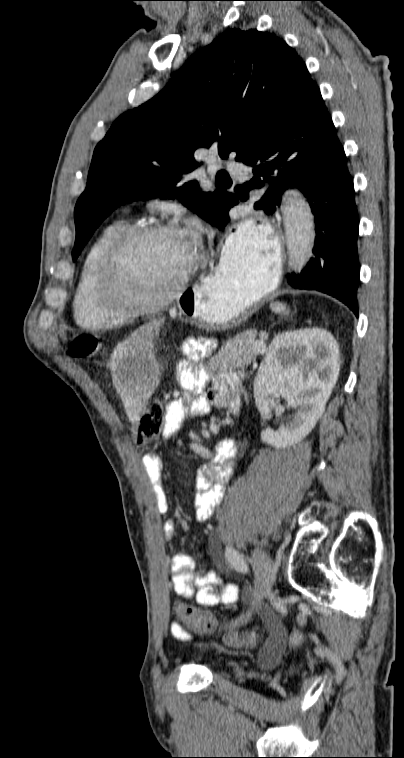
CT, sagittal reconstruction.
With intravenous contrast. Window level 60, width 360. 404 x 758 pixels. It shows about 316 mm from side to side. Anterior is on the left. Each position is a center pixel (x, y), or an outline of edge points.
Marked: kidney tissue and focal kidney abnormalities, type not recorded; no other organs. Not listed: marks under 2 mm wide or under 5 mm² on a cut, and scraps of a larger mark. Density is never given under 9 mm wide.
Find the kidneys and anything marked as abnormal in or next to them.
Left kidney tissue: outline (300, 328) (325, 328) (335, 337) (340, 348) (339, 378) (336, 381) (335, 388) (331, 393) (330, 399) (326, 404) (325, 410) (321, 418) (318, 420) (312, 430) (299, 442) (290, 445) (271, 445) (264, 441) (264, 432) (267, 430) (277, 430) (281, 426) (283, 426) (289, 421) (294, 414) (294, 411) (290, 407) (287, 407) (285, 400) (280, 396) (277, 399) (276, 407) (273, 408) (274, 411) (267, 418) (263, 418) (261, 412) (255, 403) (255, 375) (264, 360) (268, 346) (272, 340) (282, 332) (298, 330).
The left kidney shows no marked lesion here.